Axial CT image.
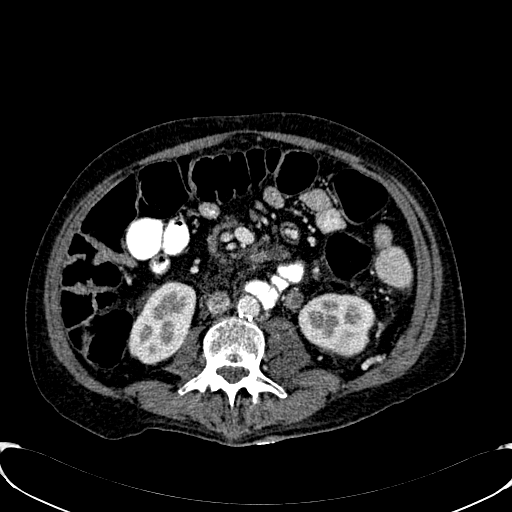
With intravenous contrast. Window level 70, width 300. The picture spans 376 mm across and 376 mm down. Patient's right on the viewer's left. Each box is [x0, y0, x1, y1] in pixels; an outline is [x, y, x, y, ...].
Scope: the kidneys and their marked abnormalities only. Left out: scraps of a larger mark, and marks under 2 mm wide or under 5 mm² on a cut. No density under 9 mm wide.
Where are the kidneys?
Right kidney [128, 280, 198, 366], at the level of its lower pole. Left kidney [296, 292, 375, 358], at the level of its lower pole.
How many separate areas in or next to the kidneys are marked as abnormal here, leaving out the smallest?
None.
No abnormality is recorded in either kidney on this cut.